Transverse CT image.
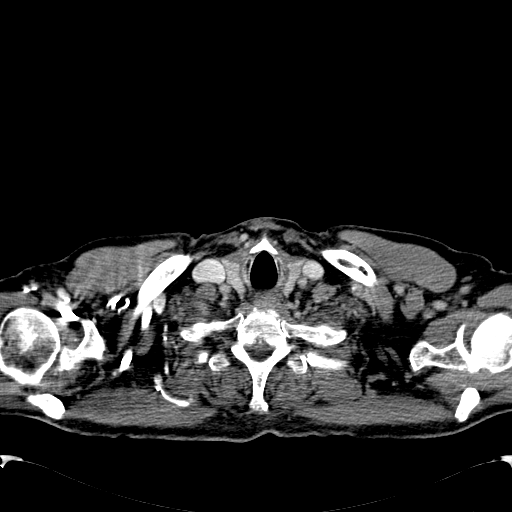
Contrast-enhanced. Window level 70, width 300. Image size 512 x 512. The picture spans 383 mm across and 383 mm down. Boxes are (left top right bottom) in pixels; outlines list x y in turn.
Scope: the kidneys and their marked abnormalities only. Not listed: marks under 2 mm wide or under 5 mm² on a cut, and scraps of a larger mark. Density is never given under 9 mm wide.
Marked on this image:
No kidney is on this slice, which lies about 26 cm above the level of the kidneys.